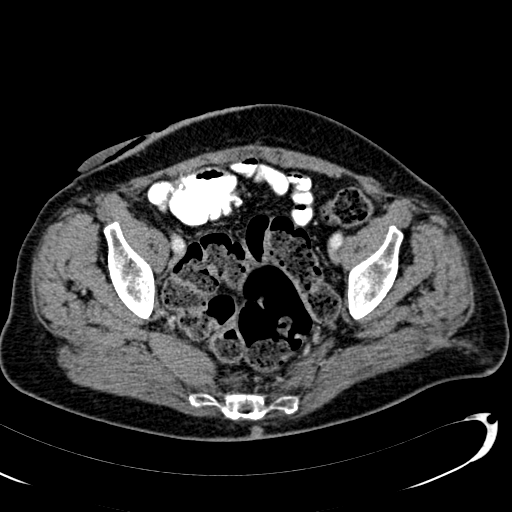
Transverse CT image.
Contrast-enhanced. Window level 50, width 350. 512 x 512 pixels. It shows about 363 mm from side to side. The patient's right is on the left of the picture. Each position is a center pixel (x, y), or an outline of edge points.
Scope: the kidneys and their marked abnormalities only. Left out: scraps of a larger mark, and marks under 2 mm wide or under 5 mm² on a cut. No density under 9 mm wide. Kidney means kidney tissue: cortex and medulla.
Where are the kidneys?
No kidney is on this slice, which lies about 9 cm below the level of the kidneys.
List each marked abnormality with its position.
None.